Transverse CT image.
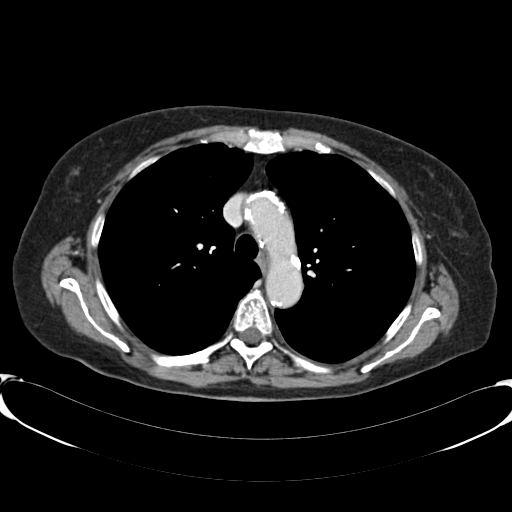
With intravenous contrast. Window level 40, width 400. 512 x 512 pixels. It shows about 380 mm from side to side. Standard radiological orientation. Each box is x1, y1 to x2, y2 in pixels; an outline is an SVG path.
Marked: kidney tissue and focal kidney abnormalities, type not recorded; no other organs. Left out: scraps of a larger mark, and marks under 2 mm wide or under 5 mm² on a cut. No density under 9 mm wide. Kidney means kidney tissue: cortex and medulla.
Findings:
This slice is about 22 cm above the level of the kidney and shows no kidney.